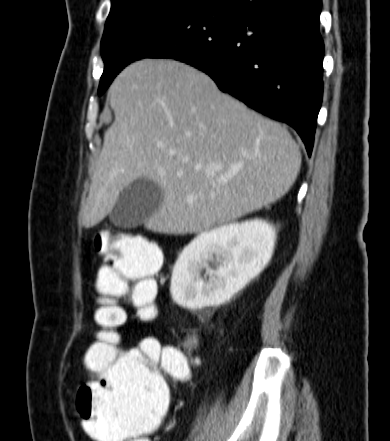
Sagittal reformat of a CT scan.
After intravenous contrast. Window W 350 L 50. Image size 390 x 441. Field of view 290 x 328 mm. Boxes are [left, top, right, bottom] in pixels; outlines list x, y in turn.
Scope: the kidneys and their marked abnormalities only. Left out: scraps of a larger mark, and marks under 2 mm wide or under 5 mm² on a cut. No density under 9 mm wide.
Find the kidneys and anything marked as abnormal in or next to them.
Right kidney tissue: outline [250, 220, 261, 220, 266, 222, 270, 224, 275, 229, 276, 232, 272, 257, 261, 272, 240, 291, 217, 308, 200, 308, 193, 312, 182, 308, 177, 304, 174, 301, 171, 293, 171, 278, 175, 263, 180, 253, 202, 232, 209, 231, 221, 226, 247, 222].
- Focal lesion of the right kidney, posterior part, 0.7 x 0.5 cm, at [272, 221, 284, 229].